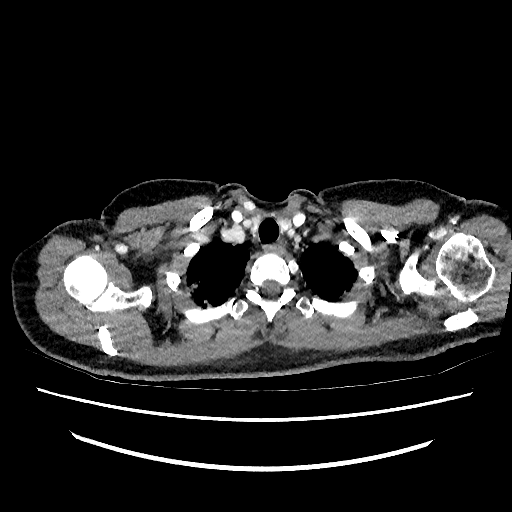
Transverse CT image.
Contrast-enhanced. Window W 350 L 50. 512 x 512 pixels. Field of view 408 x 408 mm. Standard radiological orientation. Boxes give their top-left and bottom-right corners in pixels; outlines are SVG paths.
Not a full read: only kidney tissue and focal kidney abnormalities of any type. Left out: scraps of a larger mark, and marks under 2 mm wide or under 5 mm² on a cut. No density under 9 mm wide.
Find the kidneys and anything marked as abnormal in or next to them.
The slice lies above the level of the kidneys, by roughly 25 cm; no kidney tissue is cut.